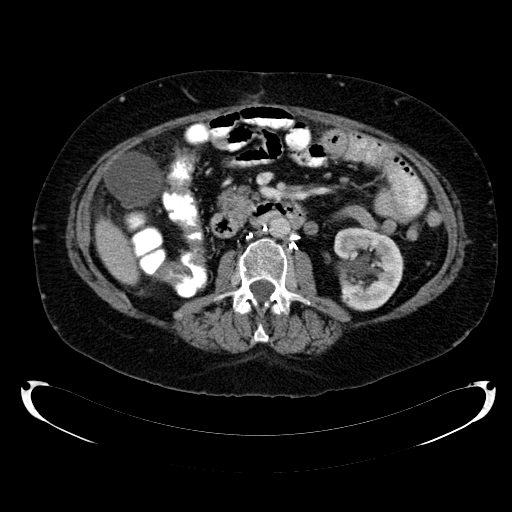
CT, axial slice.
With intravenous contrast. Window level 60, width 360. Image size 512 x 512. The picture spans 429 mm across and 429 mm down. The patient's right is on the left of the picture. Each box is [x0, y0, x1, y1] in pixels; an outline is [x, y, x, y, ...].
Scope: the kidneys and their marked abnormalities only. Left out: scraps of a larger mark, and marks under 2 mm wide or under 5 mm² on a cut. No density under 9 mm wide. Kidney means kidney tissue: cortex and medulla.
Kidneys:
The right kidney is absent. Left kidney tissue: outline [347, 228, 369, 229, 374, 230, 379, 234, 387, 235, 396, 243, 396, 245, 400, 249, 403, 258, 403, 272, 401, 282, 397, 286, 394, 294, 390, 297, 389, 300, 381, 307, 376, 309, 353, 309, 348, 307, 341, 298, 341, 272, 346, 275, 346, 278, 349, 282, 353, 284, 359, 284, 360, 287, 363, 289, 367, 289, 372, 283, 376, 281, 378, 278, 378, 274, 382, 271, 382, 261, 380, 256, 376, 253, 374, 249, 361, 248, 347, 259, 340, 258, 335, 253, 335, 236, 340, 230].
Marked area at the sinus of the left kidney, at [342, 254, 376, 279]; lesion or part of the collecting system, not told apart; attenuation near 10 HU, close to water in density.
Left renal abnormality, at [345, 296, 351, 303]; under 5 mm on this cut.